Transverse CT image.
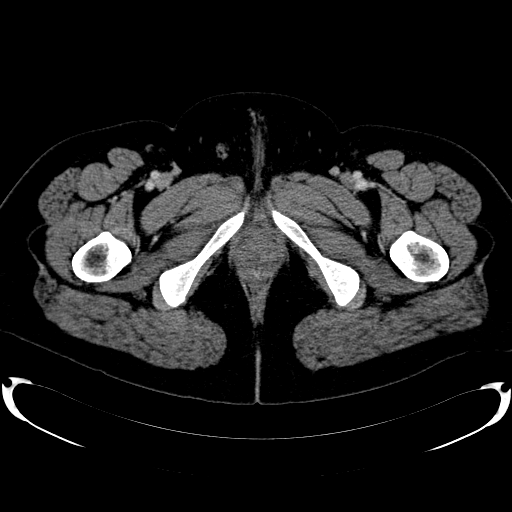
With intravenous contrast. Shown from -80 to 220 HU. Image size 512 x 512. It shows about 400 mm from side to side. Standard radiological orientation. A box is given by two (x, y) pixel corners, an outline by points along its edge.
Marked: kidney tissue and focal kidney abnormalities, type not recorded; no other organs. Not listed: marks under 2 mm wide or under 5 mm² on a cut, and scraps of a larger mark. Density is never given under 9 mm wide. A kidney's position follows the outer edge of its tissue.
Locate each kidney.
This slice is roughly 24 cm below the level of the kidneys and shows no kidney.
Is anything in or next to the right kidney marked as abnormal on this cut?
No.
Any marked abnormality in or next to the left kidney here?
No.